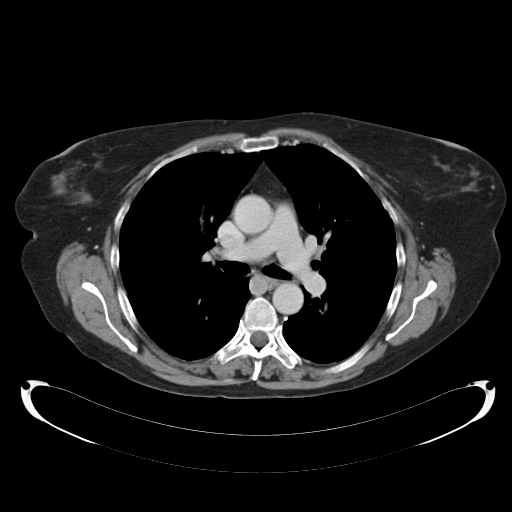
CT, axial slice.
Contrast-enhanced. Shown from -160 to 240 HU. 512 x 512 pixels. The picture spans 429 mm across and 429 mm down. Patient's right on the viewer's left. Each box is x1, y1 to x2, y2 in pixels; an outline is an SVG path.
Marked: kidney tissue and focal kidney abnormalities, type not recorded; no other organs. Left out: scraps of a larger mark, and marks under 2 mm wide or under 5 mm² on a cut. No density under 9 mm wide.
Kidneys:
This slice is roughly 15 cm above the level of the kidney and shows no kidney.